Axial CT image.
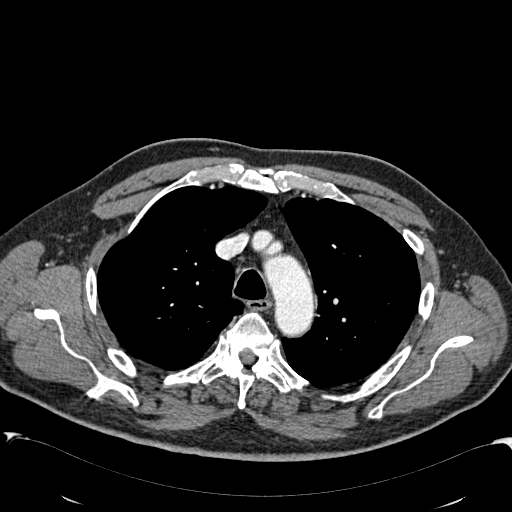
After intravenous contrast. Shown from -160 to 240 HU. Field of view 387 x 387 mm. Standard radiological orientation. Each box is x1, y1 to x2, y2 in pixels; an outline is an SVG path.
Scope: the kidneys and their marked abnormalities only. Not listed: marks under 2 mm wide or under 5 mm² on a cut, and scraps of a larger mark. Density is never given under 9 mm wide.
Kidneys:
No kidney is on this slice, which lies about 19 cm above the level of the kidneys.